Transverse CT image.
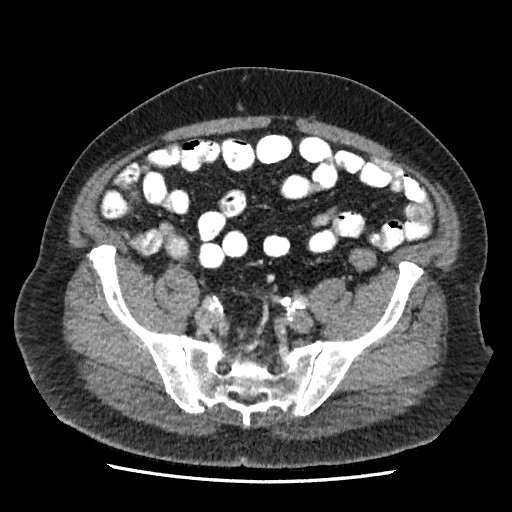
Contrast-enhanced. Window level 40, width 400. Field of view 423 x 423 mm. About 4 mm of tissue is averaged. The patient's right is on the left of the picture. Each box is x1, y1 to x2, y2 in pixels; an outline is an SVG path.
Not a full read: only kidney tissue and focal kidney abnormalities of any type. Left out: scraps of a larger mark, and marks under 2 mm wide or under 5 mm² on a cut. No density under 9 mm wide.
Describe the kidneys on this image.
The slice lies below the level of the kidneys, by about 6 cm; no kidney tissue is cut.